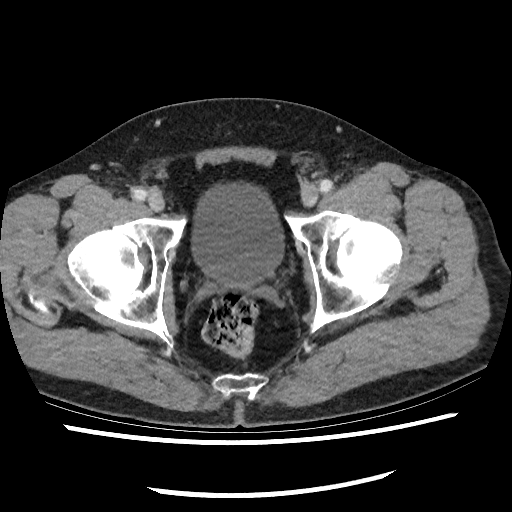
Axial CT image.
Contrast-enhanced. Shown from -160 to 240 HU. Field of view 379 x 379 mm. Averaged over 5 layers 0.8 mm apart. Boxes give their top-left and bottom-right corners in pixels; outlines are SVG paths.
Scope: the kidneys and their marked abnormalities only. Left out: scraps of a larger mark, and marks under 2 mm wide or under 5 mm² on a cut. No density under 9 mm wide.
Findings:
No kidney is on this slice, which lies roughly 18 cm below the level of the kidneys.